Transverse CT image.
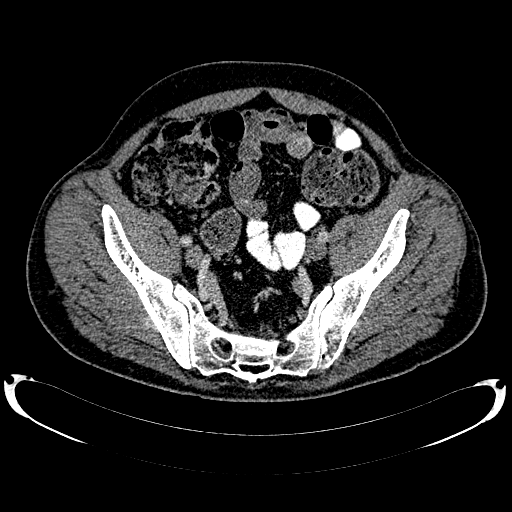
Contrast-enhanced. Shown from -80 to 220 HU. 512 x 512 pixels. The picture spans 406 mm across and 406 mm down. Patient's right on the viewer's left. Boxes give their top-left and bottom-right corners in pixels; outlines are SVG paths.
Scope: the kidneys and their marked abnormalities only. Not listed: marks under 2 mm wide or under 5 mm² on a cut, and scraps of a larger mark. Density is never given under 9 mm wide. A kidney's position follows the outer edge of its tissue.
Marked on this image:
The slice lies below the level of the kidneys, by roughly 11 cm; no kidney tissue is cut.